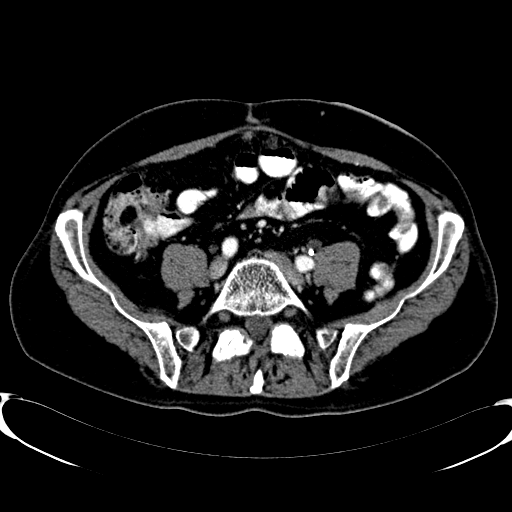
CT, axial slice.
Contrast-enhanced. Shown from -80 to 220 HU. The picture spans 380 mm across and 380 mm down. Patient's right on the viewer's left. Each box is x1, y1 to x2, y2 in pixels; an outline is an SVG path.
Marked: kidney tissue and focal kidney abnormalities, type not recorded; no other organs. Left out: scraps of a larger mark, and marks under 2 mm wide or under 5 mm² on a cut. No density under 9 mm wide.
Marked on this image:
No kidney is on this slice, which lies roughly 7 cm below the level of the kidneys.